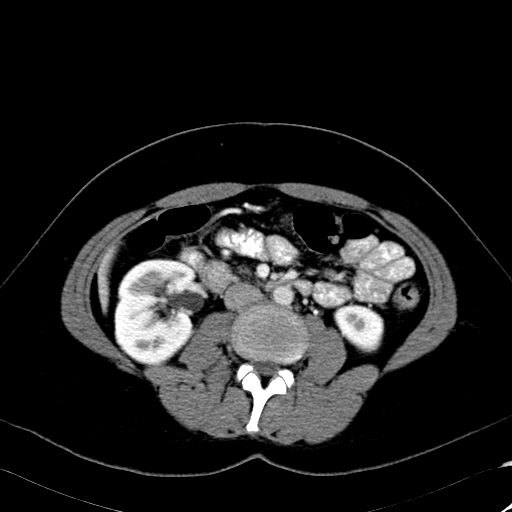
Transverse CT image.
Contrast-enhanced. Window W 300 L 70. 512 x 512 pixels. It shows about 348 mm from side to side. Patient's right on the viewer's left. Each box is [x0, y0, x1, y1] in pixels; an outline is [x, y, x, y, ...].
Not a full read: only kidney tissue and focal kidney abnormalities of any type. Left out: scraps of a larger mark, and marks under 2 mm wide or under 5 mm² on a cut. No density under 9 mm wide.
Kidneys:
The right renal parenchyma is at [113, 258, 196, 366], at the level of its mid portion. Left kidney [333, 304, 385, 352], cut through its lower pole.
No focal lesion is recorded in either kidney on this cut.